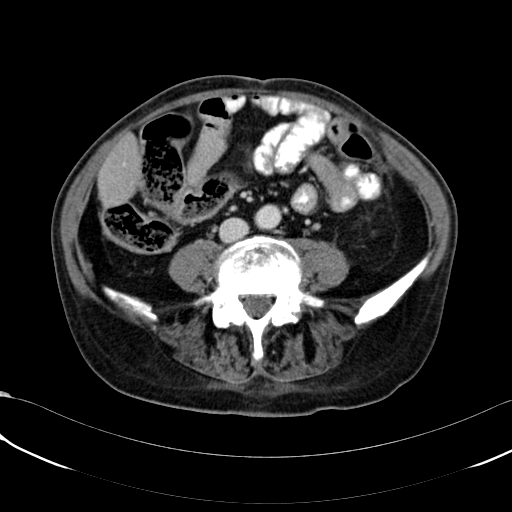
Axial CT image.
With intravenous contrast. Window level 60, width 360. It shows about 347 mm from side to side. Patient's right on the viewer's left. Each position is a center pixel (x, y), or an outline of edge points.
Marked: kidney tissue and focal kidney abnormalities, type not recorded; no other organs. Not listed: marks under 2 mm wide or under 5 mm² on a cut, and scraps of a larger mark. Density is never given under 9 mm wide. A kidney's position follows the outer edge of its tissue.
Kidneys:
The slice lies below the level of the kidneys, by less than 3 cm; no kidney tissue is cut.